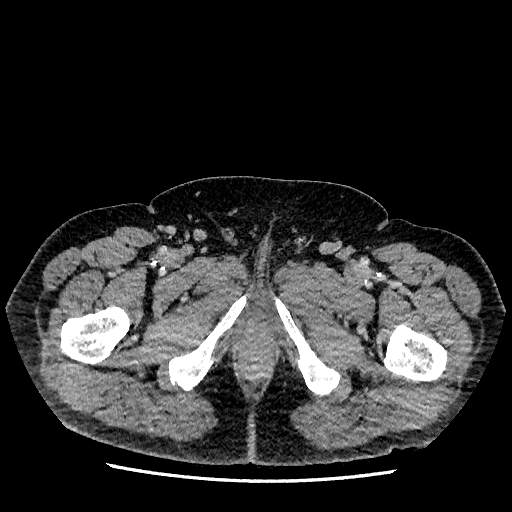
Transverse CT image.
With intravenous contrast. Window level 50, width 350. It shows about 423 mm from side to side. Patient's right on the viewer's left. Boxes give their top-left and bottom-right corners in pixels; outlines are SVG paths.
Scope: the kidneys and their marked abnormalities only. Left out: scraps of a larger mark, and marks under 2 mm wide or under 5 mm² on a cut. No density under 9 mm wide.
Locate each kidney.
No kidney is on this slice, which lies about 19 cm below the level of the kidneys.
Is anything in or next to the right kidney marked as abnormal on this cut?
No.
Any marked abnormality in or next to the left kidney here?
No.